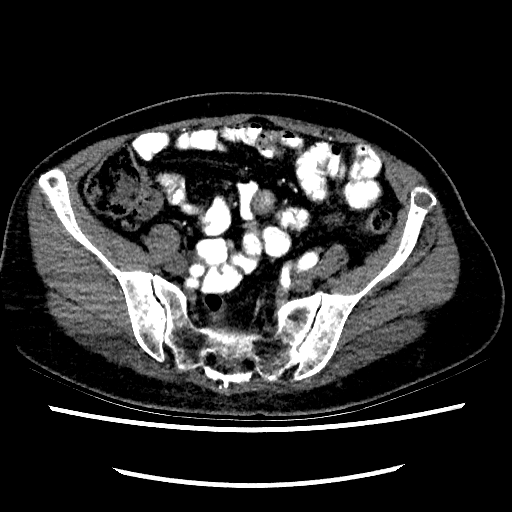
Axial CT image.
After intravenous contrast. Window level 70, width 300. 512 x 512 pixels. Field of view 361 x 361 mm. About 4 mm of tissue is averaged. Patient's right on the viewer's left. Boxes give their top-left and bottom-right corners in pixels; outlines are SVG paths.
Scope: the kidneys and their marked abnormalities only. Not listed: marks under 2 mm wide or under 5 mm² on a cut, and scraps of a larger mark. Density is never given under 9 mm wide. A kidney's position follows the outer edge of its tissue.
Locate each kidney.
The slice lies below the level of the kidneys, by about 5 cm; no kidney tissue is cut.
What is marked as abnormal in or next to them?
None.